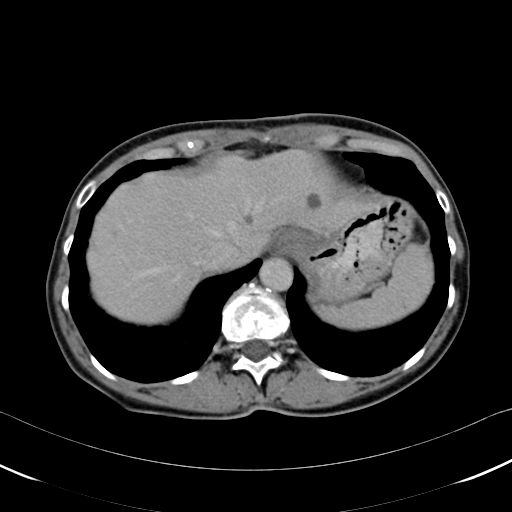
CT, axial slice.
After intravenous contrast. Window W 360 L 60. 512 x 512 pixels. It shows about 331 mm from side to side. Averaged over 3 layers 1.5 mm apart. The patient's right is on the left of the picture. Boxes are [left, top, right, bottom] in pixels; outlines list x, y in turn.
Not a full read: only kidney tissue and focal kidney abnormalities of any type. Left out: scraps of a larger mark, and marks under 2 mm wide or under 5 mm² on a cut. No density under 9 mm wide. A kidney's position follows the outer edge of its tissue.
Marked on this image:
The slice lies above the level of the kidneys, by roughly 3 cm; no kidney tissue is cut.